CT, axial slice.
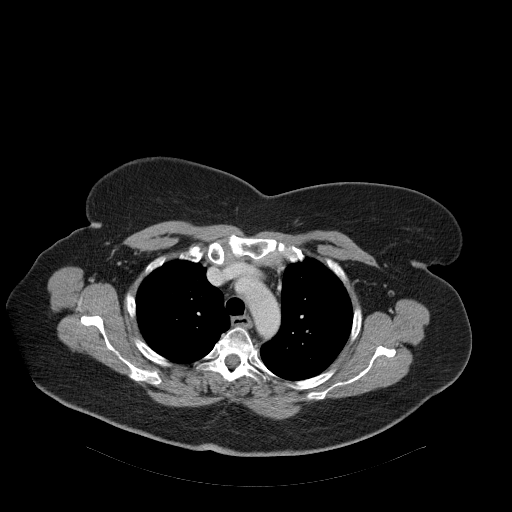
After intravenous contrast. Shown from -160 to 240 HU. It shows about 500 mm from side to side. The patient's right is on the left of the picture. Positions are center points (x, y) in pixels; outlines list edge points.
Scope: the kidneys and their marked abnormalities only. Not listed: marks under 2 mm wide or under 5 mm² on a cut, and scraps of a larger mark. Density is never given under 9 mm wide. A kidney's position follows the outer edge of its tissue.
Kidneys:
This slice is about 20 cm above the level of the kidneys and shows no kidney.